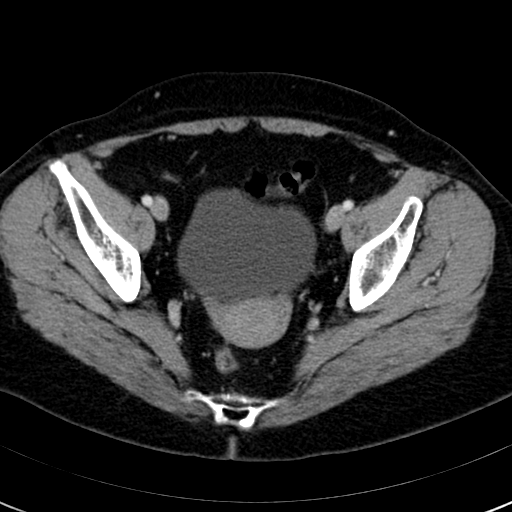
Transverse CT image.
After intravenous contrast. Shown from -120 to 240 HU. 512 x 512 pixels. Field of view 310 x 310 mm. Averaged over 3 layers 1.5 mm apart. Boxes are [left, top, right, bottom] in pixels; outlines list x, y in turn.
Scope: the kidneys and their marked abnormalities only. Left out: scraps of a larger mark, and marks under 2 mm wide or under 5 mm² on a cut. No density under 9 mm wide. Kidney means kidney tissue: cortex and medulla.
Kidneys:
This slice is roughly 16 cm below the level of the kidneys and shows no kidney.